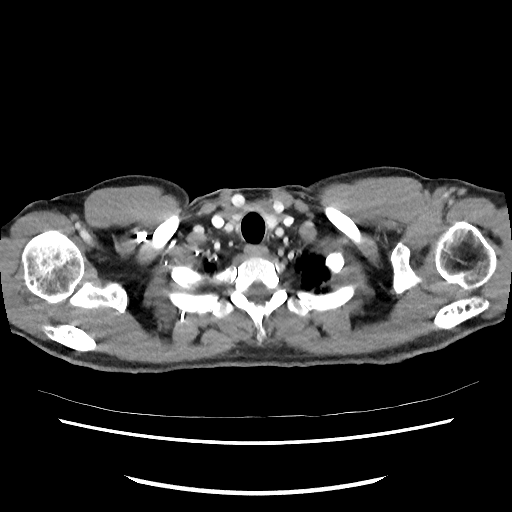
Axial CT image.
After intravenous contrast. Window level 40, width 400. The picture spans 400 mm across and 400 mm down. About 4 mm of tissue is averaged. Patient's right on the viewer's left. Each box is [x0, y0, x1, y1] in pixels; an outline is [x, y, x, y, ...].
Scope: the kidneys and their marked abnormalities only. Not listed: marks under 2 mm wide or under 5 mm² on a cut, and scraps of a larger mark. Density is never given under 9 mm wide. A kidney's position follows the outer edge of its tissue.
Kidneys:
No kidney is on this slice, which lies about 28 cm above the level of the kidneys.